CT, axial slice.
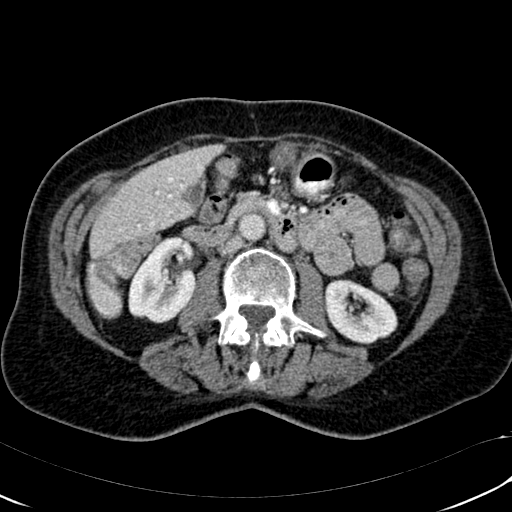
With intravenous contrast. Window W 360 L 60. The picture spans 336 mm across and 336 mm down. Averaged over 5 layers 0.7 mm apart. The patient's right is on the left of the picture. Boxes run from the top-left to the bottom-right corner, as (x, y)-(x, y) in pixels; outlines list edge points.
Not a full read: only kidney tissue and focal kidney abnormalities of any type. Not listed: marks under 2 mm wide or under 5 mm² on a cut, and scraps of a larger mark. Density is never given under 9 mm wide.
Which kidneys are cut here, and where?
The right renal parenchyma is at (126, 236)-(197, 326), cut through its mid portion. Left kidney (324, 278)-(399, 345).
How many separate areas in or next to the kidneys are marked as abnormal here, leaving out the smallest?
None.
No focal abnormality is marked in either kidney on this image.